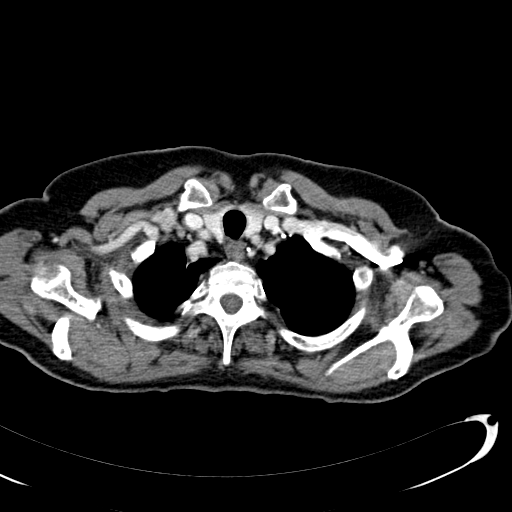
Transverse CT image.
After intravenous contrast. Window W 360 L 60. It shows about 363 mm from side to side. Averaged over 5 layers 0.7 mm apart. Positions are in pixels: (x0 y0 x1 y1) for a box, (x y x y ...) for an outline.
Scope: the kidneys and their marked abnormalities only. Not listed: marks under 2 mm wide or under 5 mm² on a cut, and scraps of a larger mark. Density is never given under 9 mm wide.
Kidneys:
The slice lies above the level of the kidneys, by about 24 cm; no kidney tissue is cut.